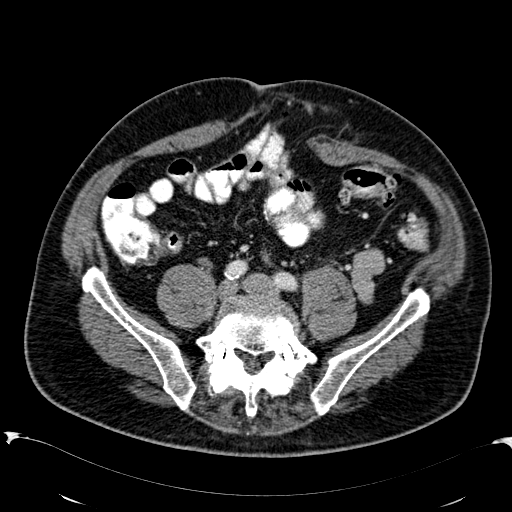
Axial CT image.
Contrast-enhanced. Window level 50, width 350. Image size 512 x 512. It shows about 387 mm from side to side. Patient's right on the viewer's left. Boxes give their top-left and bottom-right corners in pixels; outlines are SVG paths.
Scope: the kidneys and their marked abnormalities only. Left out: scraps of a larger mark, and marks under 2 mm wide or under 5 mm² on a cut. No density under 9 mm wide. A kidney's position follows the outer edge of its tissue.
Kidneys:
The slice lies below the level of the kidneys, by roughly 6 cm; no kidney tissue is cut.